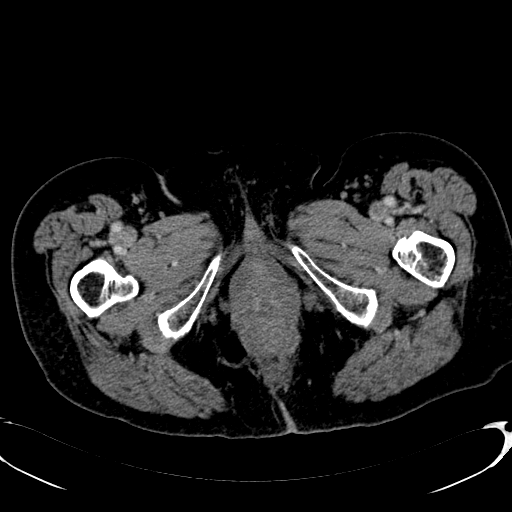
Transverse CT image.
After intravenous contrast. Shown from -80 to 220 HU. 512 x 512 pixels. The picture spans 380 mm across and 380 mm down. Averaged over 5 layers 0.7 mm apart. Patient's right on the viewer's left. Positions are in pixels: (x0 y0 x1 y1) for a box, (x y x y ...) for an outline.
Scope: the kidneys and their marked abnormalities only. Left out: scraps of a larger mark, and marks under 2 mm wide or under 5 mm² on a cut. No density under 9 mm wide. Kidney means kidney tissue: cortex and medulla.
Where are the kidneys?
No kidney is on this slice, which lies roughly 18 cm below the level of the kidneys.
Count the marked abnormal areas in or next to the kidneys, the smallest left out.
None.